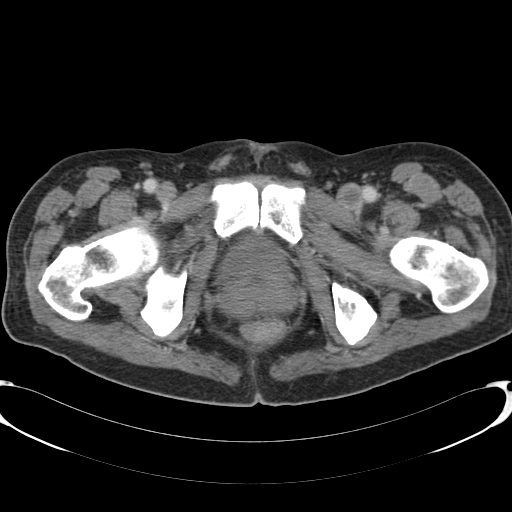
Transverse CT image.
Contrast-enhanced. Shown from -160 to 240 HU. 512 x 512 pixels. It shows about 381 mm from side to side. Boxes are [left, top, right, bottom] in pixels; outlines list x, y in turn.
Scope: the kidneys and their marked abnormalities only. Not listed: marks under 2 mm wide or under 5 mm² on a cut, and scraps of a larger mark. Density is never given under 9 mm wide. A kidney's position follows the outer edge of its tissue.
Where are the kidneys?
This slice is about 22 cm below the level of the kidneys and shows no kidney.
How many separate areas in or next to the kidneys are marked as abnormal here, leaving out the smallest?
None.